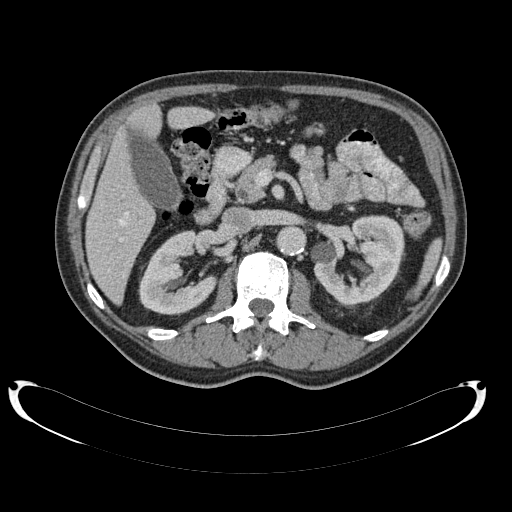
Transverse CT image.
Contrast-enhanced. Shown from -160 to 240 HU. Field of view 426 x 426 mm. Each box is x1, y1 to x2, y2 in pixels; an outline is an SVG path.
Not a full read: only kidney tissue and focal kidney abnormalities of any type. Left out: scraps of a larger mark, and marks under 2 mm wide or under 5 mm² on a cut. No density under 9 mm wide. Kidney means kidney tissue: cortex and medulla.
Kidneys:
Right kidney tissue: outline M186 231H192L195 233L193 250L190 254L181 256L176 260V262L182 269V275L179 278L171 280L166 287V289L173 293L179 292L186 288L195 286L212 275L216 278L214 289L204 302L197 307L190 309L184 313L177 315H165L150 310L143 304L140 298V284L148 264L158 248L176 235Z, cut through its mid portion. Left kidney tissue: outline M365 217H384L396 222L399 225L403 236V254L396 274L390 284L380 295L366 302L347 304L341 302L332 295L325 286L318 280L315 274L314 262L320 264H327L335 260L334 266L338 274L348 285H356L362 281L370 272L371 267L366 254L362 251L361 241L354 233L353 225L356 220Z.
Focal lesion of the left kidney, medial part, 23 mm, outline M319 242H333V244L336 248L335 258L333 261L328 264L316 263L312 261L310 258V253L314 244Z; about 15 HU inside, near water density.
No focal abnormality is marked in the right kidney on this image.